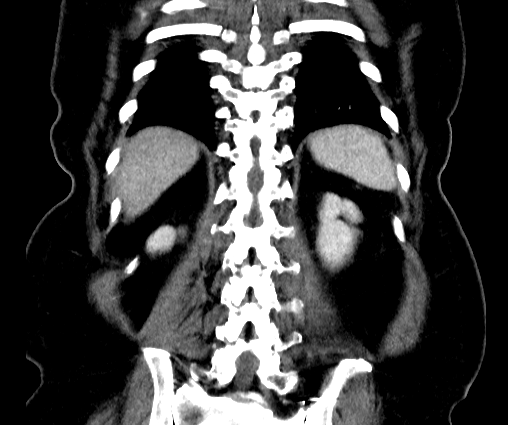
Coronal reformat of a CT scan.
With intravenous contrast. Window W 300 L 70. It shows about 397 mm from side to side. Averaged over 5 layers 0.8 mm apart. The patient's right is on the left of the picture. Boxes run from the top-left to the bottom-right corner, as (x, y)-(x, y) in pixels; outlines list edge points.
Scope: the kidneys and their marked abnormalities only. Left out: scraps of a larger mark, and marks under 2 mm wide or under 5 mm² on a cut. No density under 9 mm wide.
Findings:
Right kidney tissue: (145, 224)-(179, 255). Left kidney (315, 192)-(362, 268).
No focal lesion is recorded in either kidney on this cut.